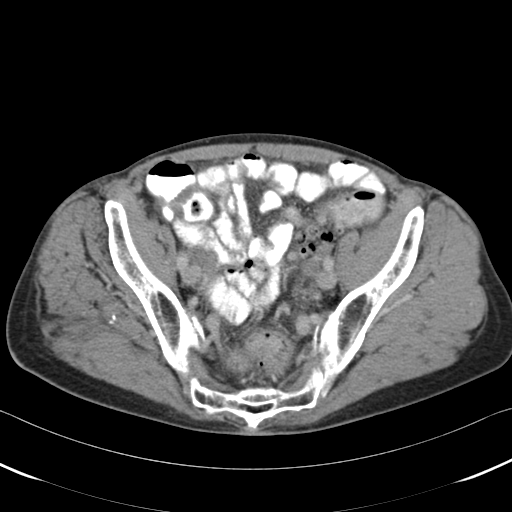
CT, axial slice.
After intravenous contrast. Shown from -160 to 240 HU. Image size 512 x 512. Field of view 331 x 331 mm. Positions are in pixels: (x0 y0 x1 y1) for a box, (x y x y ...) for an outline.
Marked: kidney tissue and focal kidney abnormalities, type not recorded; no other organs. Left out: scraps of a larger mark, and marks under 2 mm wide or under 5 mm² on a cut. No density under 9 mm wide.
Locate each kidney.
The slice lies below the level of the kidneys, by roughly 5 cm; no kidney tissue is cut.
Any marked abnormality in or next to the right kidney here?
No.
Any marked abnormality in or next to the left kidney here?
No.